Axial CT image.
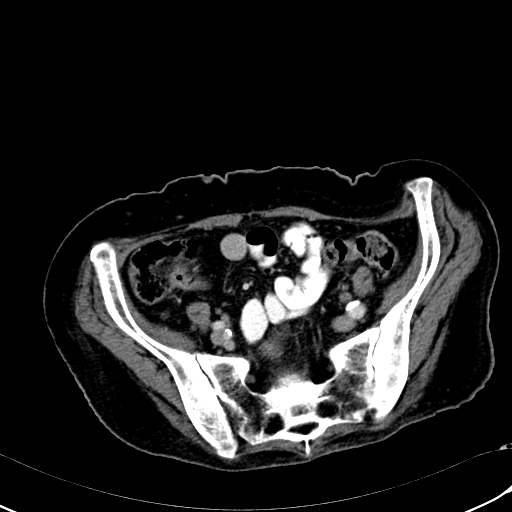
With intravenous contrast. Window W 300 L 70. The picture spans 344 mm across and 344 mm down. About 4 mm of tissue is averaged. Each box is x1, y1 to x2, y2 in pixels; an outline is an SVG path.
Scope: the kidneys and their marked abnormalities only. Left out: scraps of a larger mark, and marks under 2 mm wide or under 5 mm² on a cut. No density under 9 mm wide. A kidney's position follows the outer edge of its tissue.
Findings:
No kidney is on this slice, which lies about 7 cm below the level of the kidneys.